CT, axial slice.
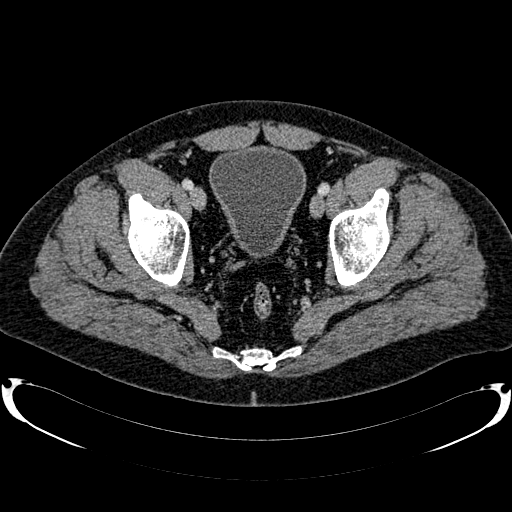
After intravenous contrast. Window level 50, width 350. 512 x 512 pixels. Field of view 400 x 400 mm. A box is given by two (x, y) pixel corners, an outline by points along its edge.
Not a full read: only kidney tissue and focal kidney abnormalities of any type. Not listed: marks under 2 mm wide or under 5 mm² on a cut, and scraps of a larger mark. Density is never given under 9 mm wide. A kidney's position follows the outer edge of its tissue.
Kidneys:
The slice lies below the level of the kidneys, by roughly 16 cm; no kidney tissue is cut.